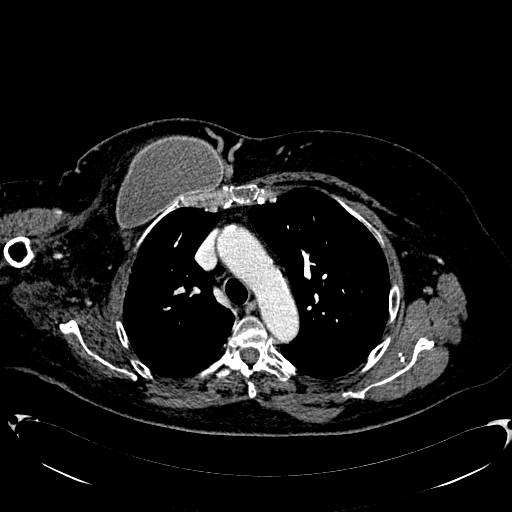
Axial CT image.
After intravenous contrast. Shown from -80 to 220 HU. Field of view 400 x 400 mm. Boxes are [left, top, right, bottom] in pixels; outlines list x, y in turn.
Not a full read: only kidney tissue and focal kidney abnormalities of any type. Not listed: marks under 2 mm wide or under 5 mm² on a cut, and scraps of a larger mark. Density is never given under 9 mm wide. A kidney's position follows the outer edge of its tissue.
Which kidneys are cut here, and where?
This slice is roughly 19 cm above the level of the kidneys and shows no kidney.
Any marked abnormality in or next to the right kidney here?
No.
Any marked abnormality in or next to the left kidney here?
No.